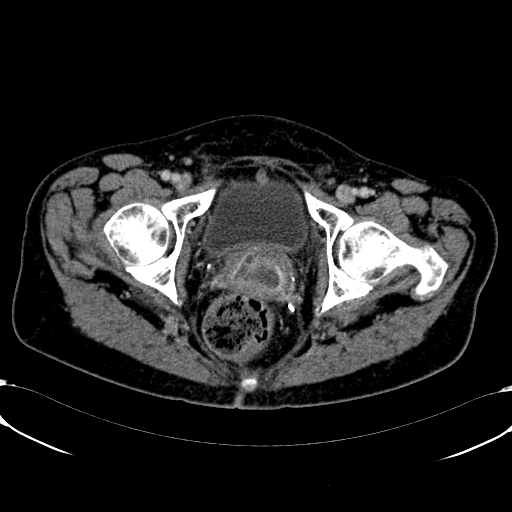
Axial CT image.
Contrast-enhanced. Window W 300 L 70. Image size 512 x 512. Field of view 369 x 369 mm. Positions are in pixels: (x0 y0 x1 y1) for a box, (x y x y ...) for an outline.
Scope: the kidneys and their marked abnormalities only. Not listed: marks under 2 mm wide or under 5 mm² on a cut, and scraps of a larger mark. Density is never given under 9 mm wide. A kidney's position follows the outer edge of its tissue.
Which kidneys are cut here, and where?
No kidney is on this slice, which lies about 16 cm below the level of the kidneys.
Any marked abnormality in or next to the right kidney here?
No.
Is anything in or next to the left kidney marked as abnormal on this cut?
No.